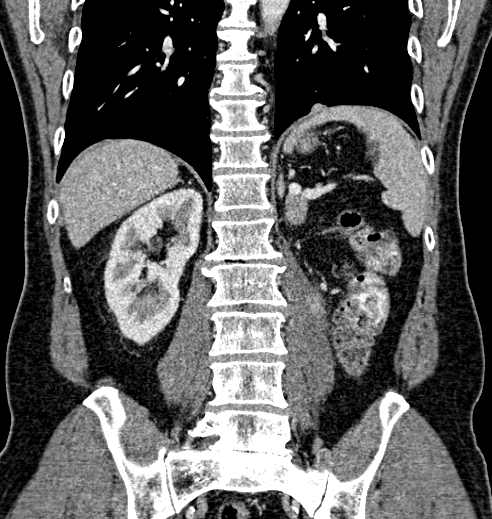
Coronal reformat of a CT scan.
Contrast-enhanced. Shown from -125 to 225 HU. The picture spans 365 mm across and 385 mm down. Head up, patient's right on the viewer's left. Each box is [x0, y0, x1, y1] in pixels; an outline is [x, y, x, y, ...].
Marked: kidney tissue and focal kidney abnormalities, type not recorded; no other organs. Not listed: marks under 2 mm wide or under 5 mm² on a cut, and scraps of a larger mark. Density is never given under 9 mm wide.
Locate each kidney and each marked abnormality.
Right kidney [102, 187, 205, 343]. The left kidney is absent.
No focal abnormality is marked in the right kidney on this image.